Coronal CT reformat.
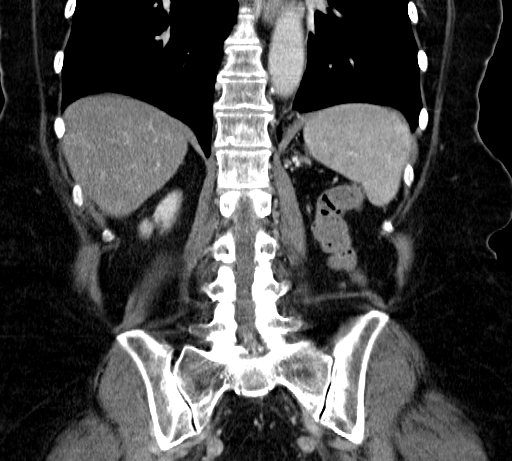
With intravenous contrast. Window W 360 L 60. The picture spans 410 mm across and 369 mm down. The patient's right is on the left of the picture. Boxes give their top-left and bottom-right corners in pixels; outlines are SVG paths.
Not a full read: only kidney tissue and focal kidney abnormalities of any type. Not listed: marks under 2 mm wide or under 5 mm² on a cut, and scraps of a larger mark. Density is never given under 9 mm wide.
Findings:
The right renal parenchyma is at x1=154 y1=195 x2=178 y2=227. No left kidney on this image.
The right kidney shows no marked focal lesion here.